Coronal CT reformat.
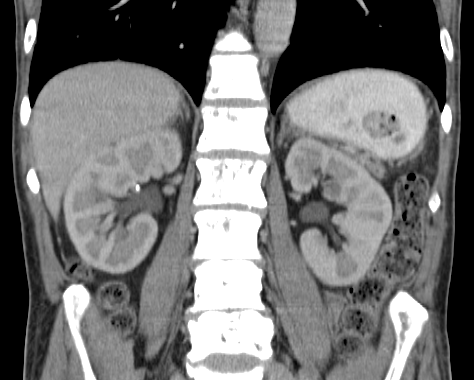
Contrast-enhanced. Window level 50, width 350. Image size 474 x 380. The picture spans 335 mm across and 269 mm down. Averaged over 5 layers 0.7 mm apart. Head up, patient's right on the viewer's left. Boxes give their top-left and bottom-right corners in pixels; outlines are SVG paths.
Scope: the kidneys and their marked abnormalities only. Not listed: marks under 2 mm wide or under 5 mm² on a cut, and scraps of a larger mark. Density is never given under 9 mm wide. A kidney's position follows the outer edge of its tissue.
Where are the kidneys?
Right kidney tissue: outline M158 129L175 130L177 132L180 139L181 148V159L179 166L172 173L165 172L163 174H152L149 180L140 181L133 189L121 198H107L104 200L115 202L113 206V209L115 211L112 220V227L110 229L111 231L116 229L126 230L131 217L137 215L141 211H147L151 213L153 219L157 223L158 232L156 238L150 252L134 269L125 274H107L84 262L77 252L68 232L65 222L64 200L66 196L69 179L77 172V168L80 164L92 154L104 148L118 144L130 137Z. Left kidney tissue: outline M306 137L317 140L343 153L359 164L373 176L382 186L392 204L393 216L389 227L380 242L375 259L370 265L363 278L354 284L331 287L323 283L309 267L300 247V235L303 231H306L308 229H318L328 242L329 247L332 248L335 252L342 251L344 249L343 243L347 241L344 235L340 233V227L343 223L342 219L344 217L338 214L344 209L347 203L332 195H323L322 191L324 190V187L320 181L316 184L309 193H297L286 175L285 163L289 150L297 140Z.
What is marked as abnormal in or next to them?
- Lesion of the left kidney, at x1=332 y1=187 x2=343 y2=195; only its edge is cut here.
No focal abnormality is marked in the right kidney on this image.